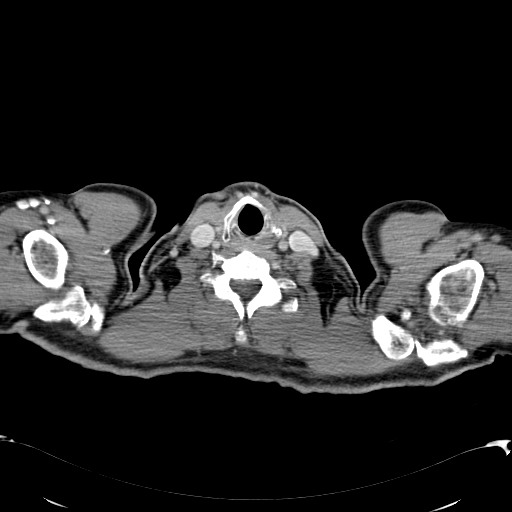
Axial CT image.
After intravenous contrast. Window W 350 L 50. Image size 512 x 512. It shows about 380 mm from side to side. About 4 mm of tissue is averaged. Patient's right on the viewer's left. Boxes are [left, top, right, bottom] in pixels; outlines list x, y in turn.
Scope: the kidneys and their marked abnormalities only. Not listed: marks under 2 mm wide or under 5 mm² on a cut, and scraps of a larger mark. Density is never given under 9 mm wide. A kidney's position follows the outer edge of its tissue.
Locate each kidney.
This slice is roughly 28 cm above the level of the kidneys and shows no kidney.
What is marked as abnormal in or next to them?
None.